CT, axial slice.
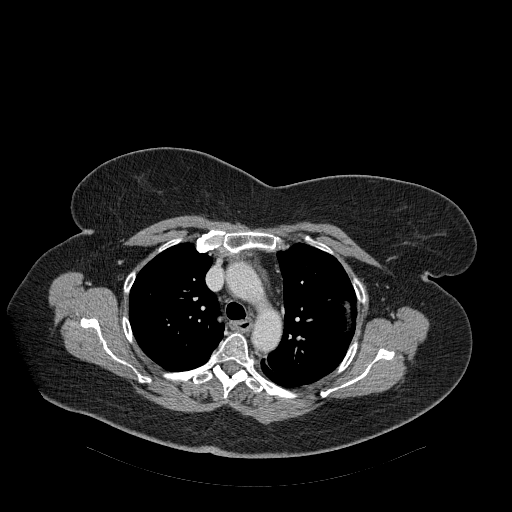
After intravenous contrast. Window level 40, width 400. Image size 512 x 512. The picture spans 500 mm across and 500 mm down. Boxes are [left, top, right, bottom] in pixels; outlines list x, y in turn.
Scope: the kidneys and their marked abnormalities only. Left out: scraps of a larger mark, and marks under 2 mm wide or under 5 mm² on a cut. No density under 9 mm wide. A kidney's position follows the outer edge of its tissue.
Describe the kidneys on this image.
The slice lies above the level of the kidneys, by roughly 18 cm; no kidney tissue is cut.